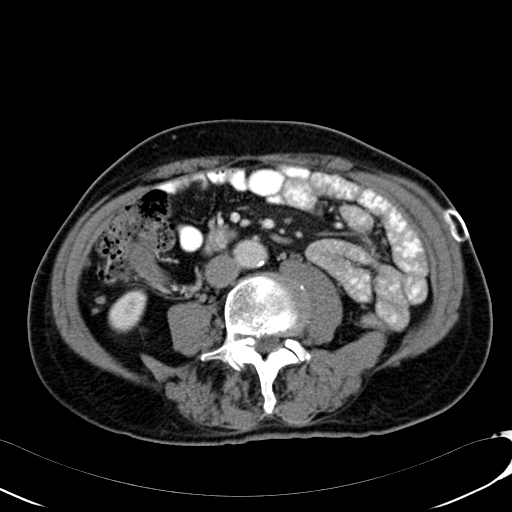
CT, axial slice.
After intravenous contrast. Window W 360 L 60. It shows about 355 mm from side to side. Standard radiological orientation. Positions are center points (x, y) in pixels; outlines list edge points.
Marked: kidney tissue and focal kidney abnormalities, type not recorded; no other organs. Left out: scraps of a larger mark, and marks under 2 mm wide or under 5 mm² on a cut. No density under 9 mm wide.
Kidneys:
Right kidney tissue: outline (129, 293) (142, 293) (146, 297) (146, 305) (144, 312) (141, 318) (132, 328) (126, 330) (115, 329) (112, 327) (110, 322) (111, 311) (115, 304), at the level of its lower pole. The left kidney is not seen on this cut.
No focal abnormality is marked in the right kidney on this image.